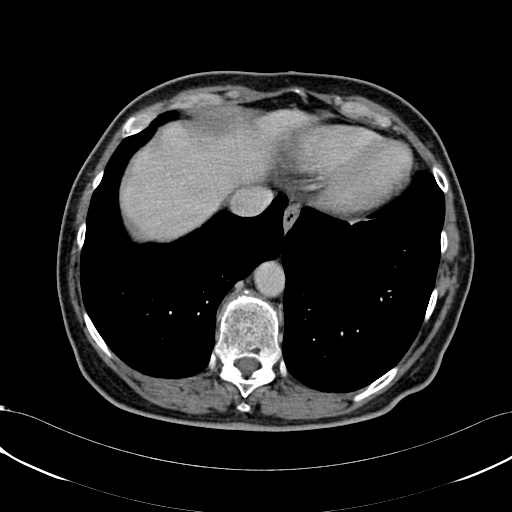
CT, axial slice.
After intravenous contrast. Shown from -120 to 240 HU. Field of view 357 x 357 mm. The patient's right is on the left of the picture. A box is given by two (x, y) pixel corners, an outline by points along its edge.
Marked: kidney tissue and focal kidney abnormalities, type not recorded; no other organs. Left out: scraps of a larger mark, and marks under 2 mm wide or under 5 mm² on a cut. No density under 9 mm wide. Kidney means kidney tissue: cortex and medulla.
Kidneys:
This slice is roughly 7 cm above the level of the kidneys and shows no kidney.